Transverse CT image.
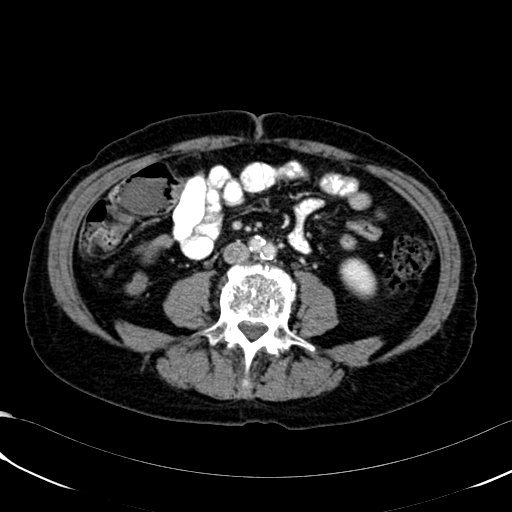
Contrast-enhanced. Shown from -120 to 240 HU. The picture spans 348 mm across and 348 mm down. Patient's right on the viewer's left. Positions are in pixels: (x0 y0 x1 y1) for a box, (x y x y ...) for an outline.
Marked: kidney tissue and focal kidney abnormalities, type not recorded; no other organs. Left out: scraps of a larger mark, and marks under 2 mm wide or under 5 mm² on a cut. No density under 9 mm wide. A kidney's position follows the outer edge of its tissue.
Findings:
The right kidney is not seen on this cut. Left kidney (338 257 378 299); the slice crosses its lower pole.
No abnormality is recorded in the left kidney on this cut.